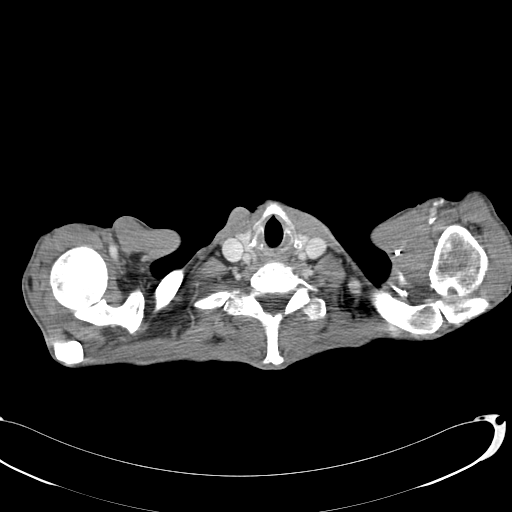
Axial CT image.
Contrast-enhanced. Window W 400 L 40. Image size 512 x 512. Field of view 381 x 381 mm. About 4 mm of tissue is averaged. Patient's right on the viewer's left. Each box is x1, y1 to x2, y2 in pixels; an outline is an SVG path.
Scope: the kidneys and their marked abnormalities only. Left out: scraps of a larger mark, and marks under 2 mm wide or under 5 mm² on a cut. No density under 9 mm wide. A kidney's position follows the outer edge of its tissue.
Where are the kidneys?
This slice is about 34 cm above the level of the kidney and shows no kidney.
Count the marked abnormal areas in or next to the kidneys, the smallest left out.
None.